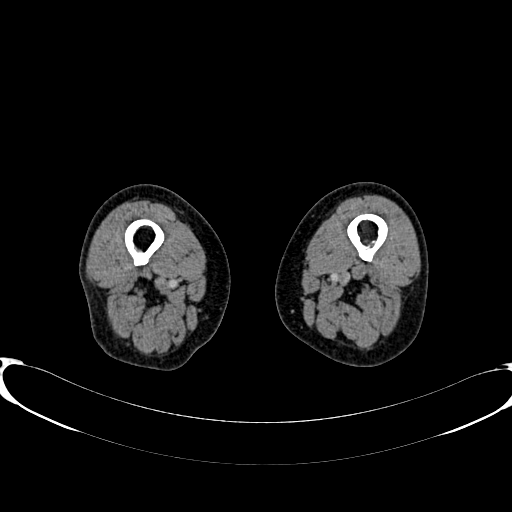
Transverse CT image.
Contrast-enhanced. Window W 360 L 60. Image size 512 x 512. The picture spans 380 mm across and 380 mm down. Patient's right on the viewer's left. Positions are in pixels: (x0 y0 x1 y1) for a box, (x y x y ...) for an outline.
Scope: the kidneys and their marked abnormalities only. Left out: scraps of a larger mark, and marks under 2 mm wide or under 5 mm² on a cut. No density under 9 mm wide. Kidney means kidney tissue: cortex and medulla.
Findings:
No kidney is on this slice, which lies roughly 42 cm below the level of the kidneys.